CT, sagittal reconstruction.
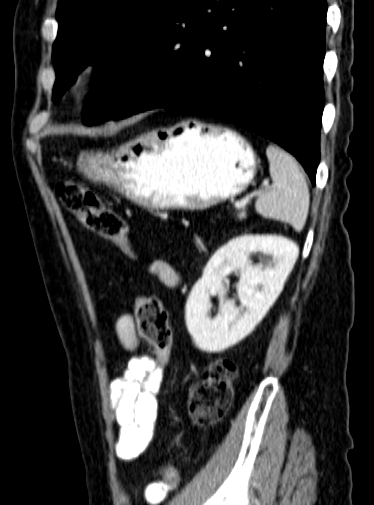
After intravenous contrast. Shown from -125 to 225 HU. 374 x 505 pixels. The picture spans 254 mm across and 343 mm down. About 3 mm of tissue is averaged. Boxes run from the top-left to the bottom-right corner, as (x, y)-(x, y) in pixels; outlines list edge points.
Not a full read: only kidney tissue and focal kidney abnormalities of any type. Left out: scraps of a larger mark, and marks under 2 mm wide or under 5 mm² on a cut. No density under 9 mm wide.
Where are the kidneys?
Left kidney tissue: (183, 232)-(301, 355).
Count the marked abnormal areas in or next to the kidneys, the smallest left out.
None.
No focal lesion is recorded in the left kidney on this cut.